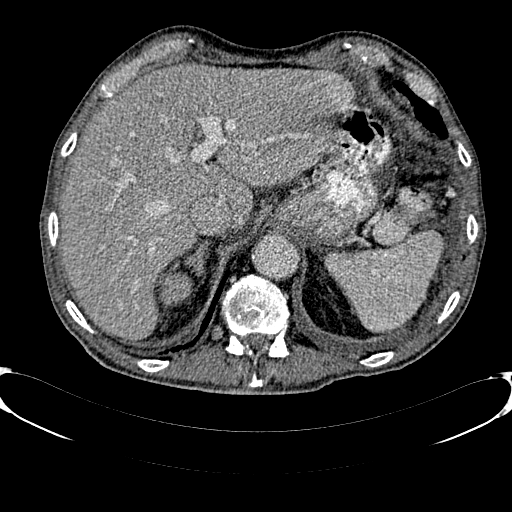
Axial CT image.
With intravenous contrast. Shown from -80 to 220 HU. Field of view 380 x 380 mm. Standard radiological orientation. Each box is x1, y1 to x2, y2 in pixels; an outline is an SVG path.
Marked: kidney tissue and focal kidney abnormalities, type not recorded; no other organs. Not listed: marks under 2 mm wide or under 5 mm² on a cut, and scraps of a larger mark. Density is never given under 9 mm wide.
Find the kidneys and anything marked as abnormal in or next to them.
Right kidney x1=158 y1=272 x2=194 y2=305. The left kidney is not seen on this cut.
No focal abnormality is marked in the right kidney on this image.